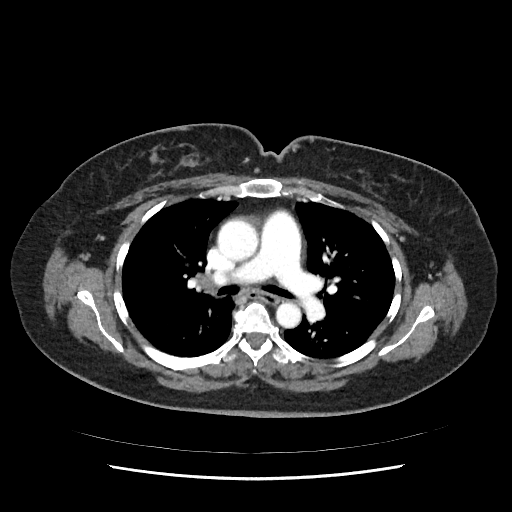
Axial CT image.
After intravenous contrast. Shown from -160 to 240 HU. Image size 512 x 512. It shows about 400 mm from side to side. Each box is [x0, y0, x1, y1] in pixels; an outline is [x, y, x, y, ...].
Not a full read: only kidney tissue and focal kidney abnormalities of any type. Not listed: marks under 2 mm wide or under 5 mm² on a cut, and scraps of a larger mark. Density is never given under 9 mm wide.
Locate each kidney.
No kidney is on this slice, which lies about 14 cm above the level of the kidneys.
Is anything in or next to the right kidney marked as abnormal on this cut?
No.
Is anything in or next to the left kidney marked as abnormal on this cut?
No.